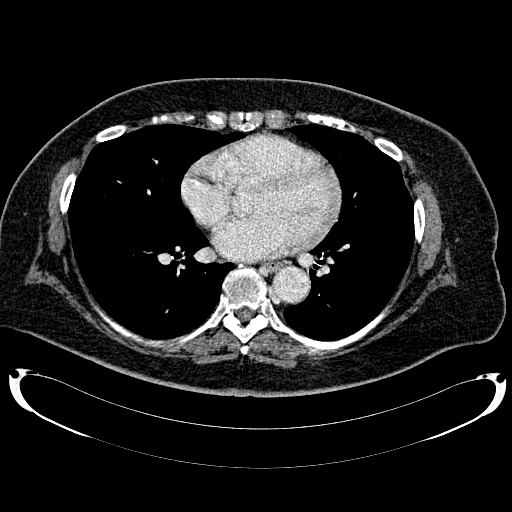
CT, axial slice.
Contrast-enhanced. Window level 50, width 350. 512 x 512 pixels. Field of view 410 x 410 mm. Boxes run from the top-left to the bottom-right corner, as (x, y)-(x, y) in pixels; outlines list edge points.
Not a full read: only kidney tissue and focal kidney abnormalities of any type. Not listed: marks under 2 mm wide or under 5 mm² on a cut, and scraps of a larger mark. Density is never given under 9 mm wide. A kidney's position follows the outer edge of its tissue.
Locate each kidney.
The slice lies above the level of the kidney, by roughly 16 cm; no kidney tissue is cut.
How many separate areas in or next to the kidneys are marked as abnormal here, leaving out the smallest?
None.